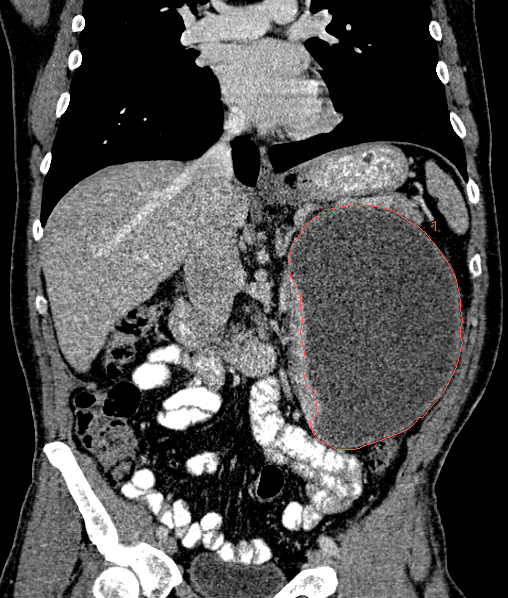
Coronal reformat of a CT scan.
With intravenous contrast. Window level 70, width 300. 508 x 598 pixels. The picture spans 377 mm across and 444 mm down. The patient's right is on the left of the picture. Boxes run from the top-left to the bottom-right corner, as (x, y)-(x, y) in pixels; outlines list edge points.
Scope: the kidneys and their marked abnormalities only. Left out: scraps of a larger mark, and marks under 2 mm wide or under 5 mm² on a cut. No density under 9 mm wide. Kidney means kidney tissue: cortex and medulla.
The right kidney is not seen on this cut. Left kidney tissue: outline (290, 267) (292, 276) (302, 293) (302, 310) (304, 316) (302, 332) (306, 350) (305, 374) (308, 385) (316, 391) (316, 398) (320, 407) (318, 409) (319, 412) (317, 417) (312, 423) (312, 426) (309, 425) (306, 417) (300, 392) (291, 370) (292, 346) (285, 329) (285, 315) (282, 313) (281, 310) (280, 300) (282, 284).
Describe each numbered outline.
1. 180 mm focal abnormality of the left kidney, about 15 HU inside, darker than the nearby kidney tissue (about 95 HU).